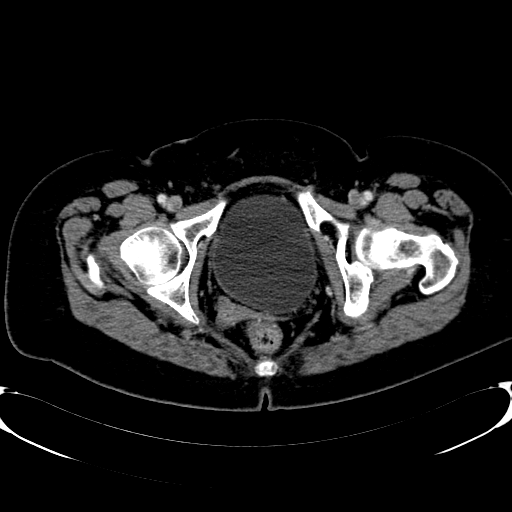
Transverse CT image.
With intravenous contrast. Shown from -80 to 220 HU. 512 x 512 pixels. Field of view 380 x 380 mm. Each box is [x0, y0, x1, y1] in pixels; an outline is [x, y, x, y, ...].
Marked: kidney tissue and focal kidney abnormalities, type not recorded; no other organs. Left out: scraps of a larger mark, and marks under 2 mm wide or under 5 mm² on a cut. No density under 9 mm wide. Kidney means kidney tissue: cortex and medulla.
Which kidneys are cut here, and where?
No kidney is on this slice, which lies about 16 cm below the level of the kidney.
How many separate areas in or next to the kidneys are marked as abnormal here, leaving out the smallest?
None.